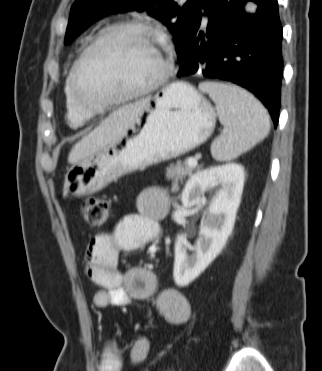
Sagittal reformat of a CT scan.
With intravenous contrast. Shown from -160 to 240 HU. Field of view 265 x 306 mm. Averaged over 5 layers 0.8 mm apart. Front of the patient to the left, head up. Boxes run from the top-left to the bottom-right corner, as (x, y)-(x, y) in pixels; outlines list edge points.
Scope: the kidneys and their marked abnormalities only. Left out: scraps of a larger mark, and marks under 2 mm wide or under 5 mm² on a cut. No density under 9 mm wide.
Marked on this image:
Left kidney (172, 161)-(247, 288).
The left kidney shows no marked abnormality here.